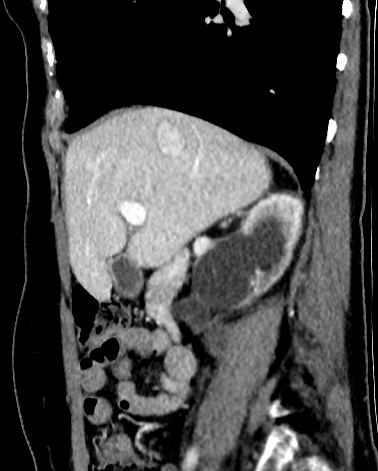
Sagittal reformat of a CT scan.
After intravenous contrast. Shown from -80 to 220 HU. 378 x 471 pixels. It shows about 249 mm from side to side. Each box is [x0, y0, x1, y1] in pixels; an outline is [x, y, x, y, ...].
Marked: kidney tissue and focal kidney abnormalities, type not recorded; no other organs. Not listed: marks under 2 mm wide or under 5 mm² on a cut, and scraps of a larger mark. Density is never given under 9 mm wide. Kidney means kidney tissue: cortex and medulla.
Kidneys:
Right kidney tissue: outline [282, 192, 301, 199, 303, 202, 304, 212, 301, 234, 294, 249, 292, 259, 281, 279, 269, 291, 263, 293, 258, 297, 252, 297, 250, 302, 248, 304, 244, 304, 244, 301, 253, 293, 254, 288, 252, 283, 255, 279, 256, 272, 259, 270, 268, 271, 285, 254, 284, 240, 281, 234, 276, 230, 275, 227, 277, 225, 273, 220, 265, 220, 262, 223, 260, 223, 258, 225, 259, 227, 251, 233, 244, 231, 244, 224, 253, 207, 262, 200, 266, 199, 271, 194].
No focal abnormality is marked in the right kidney on this image.